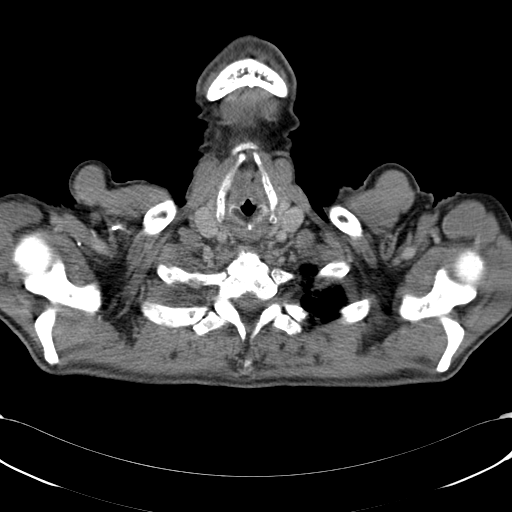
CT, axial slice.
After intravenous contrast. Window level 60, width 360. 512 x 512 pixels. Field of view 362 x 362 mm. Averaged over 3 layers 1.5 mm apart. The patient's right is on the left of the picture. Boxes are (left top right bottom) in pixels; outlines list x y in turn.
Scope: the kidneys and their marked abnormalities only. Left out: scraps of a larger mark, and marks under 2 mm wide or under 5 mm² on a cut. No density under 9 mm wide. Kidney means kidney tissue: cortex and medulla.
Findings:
This slice is roughly 29 cm above the level of the kidneys and shows no kidney.